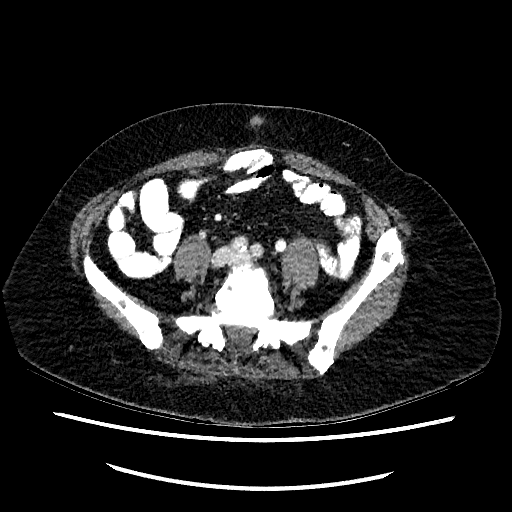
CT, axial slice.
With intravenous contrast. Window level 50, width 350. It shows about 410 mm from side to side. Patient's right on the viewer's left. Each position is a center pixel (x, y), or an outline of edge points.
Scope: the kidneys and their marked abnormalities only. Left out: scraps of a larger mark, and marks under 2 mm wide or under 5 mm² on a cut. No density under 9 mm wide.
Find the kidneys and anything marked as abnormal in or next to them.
The slice lies below the level of the kidneys, by less than 3 cm; no kidney tissue is cut.